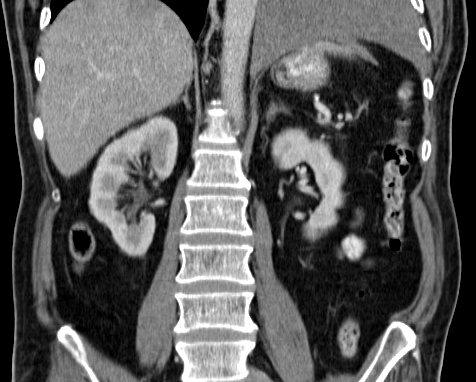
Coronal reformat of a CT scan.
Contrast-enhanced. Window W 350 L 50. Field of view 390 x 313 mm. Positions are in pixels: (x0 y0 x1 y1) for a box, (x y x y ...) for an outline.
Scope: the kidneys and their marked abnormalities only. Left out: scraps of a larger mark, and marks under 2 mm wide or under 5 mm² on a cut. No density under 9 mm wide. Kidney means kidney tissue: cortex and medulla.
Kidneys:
Right kidney (87 115 180 259). Left kidney tissue: (271 128 345 240).
The left kidney shows no marked abnormality here.